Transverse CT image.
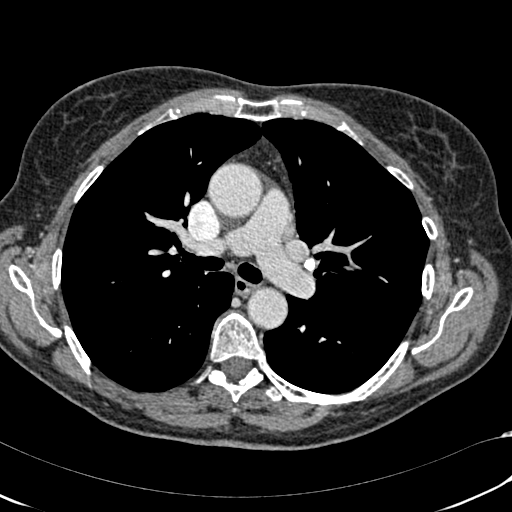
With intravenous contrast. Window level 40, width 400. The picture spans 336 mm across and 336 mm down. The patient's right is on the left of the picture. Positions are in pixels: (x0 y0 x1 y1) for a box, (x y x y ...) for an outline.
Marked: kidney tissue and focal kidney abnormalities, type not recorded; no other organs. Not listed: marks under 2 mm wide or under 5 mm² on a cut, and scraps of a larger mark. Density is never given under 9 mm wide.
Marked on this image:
This slice is about 15 cm above the level of the kidneys and shows no kidney.